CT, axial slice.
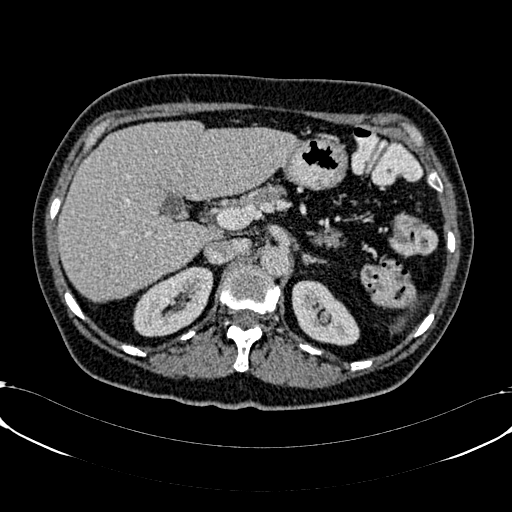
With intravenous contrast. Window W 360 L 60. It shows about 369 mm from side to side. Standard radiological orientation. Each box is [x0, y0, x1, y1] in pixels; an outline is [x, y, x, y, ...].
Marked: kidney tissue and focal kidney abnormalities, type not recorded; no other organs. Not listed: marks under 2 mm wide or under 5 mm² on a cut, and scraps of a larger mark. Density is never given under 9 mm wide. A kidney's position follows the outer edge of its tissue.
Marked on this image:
Right kidney tissue: outline [192, 267, 206, 268, 210, 270, 213, 275, 212, 289, 208, 297, 207, 304, 200, 316, 187, 327, 175, 333, 157, 337, 147, 337, 139, 334, 134, 327, 133, 318, 135, 310, 142, 297, 157, 283], cut through its upper pole. Left kidney tissue: outline [301, 281, 315, 281, 321, 283, 331, 292, 336, 299, 345, 305, 346, 309, 353, 316, 360, 330, 359, 339, 355, 343, 350, 346, 340, 346, 325, 342, 322, 343, 312, 338, 302, 330, 295, 316, 292, 303, 292, 291, 295, 285]; the slice crosses its upper pole.
No focal abnormality is recorded in either kidney on this cut.